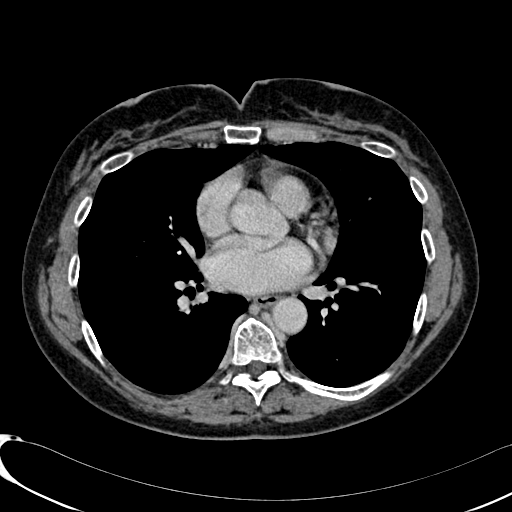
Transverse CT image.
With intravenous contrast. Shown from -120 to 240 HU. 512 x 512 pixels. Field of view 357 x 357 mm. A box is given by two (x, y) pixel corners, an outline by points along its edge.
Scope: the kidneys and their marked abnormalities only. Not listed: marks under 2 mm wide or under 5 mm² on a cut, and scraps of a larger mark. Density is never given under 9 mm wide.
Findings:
No kidney is on this slice, which lies roughly 11 cm above the level of the kidneys.